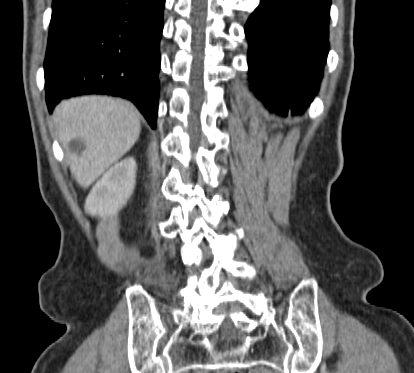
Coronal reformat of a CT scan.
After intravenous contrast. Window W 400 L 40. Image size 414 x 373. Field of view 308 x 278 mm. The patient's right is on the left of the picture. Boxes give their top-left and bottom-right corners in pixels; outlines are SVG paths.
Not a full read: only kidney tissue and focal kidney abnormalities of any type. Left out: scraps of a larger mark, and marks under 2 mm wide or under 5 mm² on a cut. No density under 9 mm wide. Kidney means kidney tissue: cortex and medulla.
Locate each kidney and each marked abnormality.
Right kidney x1=82 y1=153 x2=139 y2=220. No left kidney on this image.
The right kidney shows no marked focal abnormality here.